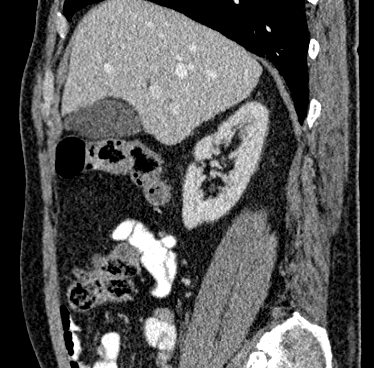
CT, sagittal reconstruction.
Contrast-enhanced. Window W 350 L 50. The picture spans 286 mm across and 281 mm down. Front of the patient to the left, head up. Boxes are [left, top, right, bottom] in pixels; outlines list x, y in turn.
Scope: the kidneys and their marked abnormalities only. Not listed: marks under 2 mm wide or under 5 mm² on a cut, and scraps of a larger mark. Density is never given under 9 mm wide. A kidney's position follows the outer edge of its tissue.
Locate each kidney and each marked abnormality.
Right kidney tissue: [181, 97, 270, 232].
The right kidney shows no marked abnormality here.